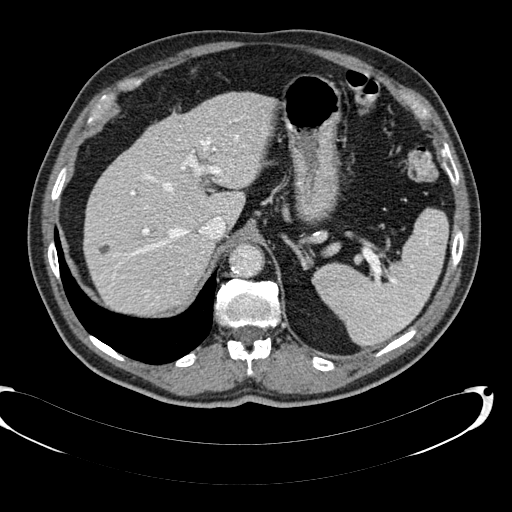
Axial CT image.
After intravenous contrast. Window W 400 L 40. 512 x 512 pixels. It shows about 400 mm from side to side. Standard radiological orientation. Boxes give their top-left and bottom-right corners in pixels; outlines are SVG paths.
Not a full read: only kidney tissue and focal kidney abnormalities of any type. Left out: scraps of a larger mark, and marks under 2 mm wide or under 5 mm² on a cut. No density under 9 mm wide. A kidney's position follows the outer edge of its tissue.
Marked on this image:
The slice lies above the level of the kidney, by about 3 cm; no kidney tissue is cut.